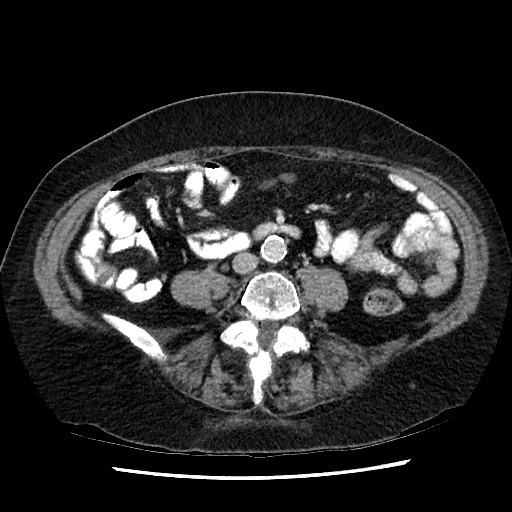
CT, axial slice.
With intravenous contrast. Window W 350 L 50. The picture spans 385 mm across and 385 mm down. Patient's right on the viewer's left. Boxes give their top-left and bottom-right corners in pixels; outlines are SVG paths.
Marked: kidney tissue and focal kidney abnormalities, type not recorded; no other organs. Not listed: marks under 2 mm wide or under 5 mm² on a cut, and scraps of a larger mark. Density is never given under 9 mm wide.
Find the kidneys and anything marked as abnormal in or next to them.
This slice is roughly 3 cm below the level of the kidneys and shows no kidney.